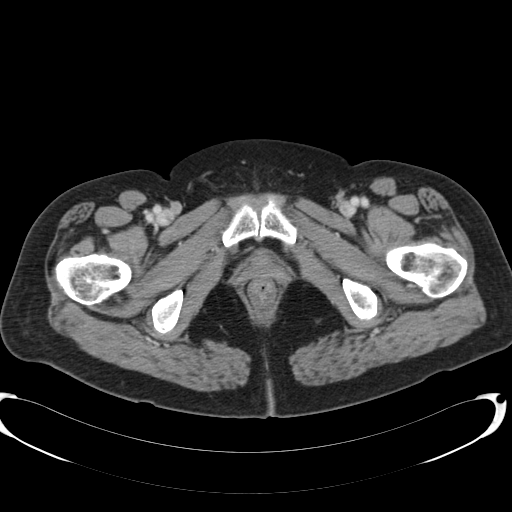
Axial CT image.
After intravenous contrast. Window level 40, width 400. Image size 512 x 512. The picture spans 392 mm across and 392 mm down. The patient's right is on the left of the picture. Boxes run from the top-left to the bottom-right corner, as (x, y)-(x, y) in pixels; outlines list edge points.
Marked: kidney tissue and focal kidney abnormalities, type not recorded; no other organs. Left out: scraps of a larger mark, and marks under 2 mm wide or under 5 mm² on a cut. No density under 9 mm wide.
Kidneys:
The slice lies below the level of the kidneys, by roughly 19 cm; no kidney tissue is cut.